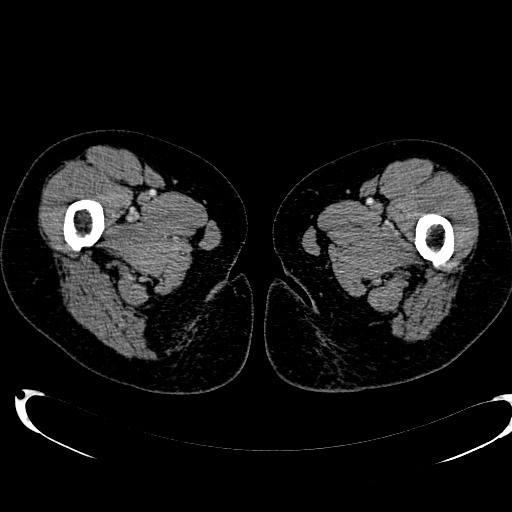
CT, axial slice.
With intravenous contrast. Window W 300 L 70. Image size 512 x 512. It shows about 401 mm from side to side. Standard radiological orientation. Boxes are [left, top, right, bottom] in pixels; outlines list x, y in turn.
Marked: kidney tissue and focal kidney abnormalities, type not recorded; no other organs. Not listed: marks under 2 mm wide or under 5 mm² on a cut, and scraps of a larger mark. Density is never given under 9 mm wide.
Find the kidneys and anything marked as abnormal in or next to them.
No kidney is on this slice, which lies about 24 cm below the level of the kidneys.